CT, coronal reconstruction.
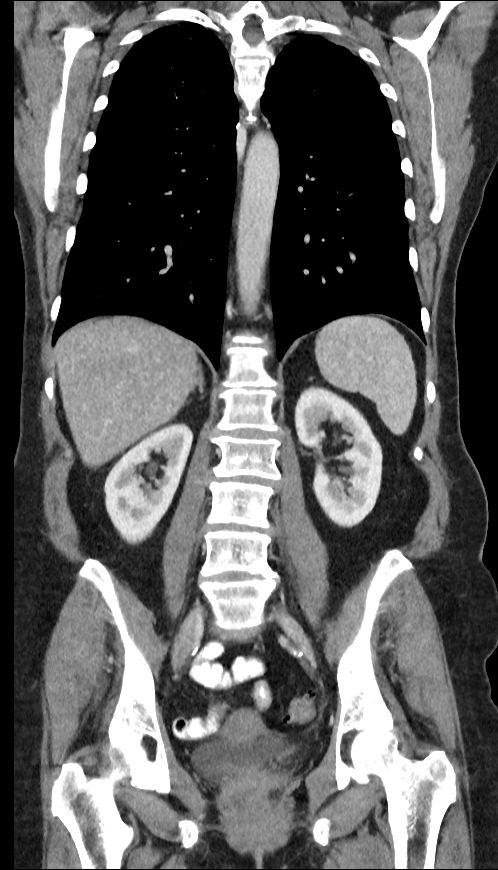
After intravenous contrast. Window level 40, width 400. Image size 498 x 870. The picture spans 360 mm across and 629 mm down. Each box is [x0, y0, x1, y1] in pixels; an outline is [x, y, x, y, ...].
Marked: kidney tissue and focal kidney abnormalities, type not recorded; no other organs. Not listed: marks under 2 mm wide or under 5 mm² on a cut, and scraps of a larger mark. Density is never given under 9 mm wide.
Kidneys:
Right kidney tissue: outline [179, 424, 186, 425, 191, 430, 193, 441, 181, 471, 177, 486, 164, 514, 157, 525, 140, 540, 132, 541, 126, 537, 116, 526, 107, 510, 105, 494, 105, 484, 107, 478, 117, 463, 135, 445, 162, 429]. Left kidney tissue: outline [311, 388, 318, 388, 336, 394, 344, 401, 349, 403, 364, 418, 370, 431, 378, 442, 382, 452, 381, 486, 374, 506, 371, 511, 361, 521, 354, 525, 341, 525, 331, 520, 321, 505, 314, 489, 314, 479, 316, 473, 319, 470, 334, 482, 340, 482, 345, 484, 348, 493, 350, 491, 351, 484, 349, 481, 356, 469, 351, 461, 344, 456, 353, 447, 355, 438, 349, 432, 344, 431, 334, 420, 327, 420, 321, 427, 322, 437, 317, 443, 317, 446, 309, 447, 302, 443, 297, 434, 295, 423, 295, 408, 304, 392].
No lesion is recorded in either kidney on this cut.